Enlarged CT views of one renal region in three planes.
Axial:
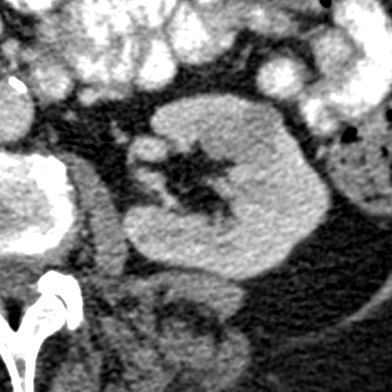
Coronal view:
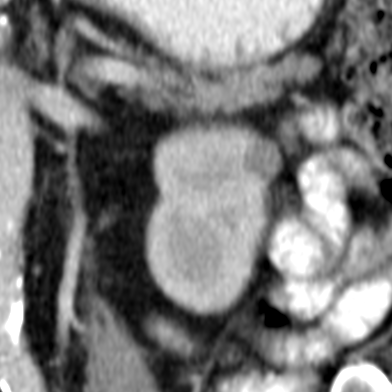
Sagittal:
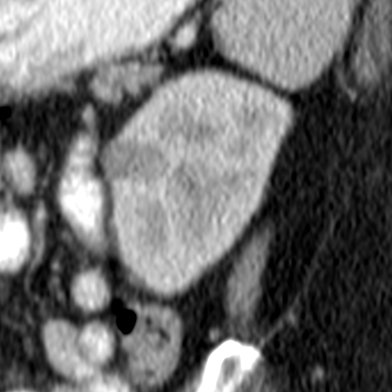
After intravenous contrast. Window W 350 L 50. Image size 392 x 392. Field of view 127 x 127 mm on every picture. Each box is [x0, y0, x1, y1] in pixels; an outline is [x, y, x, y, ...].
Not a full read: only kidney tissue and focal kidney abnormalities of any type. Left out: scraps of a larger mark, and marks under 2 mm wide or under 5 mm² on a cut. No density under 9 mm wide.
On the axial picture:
Left kidney tissue: outline [197, 95, 239, 95, 243, 99, 253, 102, 253, 106, 246, 111, 246, 118, 255, 127, 268, 129, 272, 125, 282, 123, 283, 128, 296, 141, 301, 155, 324, 183, 324, 187, 329, 194, 328, 214, 320, 222, 315, 232, 301, 239, 294, 246, 290, 254, 275, 269, 271, 269, 255, 278, 228, 278, 188, 264, 164, 264, 162, 262, 155, 262, 149, 258, 143, 257, 134, 248, 134, 245, 127, 238, 125, 232, 125, 215, 137, 205, 142, 207, 172, 209, 179, 214, 197, 214, 211, 225, 220, 225, 225, 228, 235, 223, 235, 218, 232, 214, 232, 203, 237, 194, 239, 184, 230, 177, 232, 161, 226, 157, 210, 157, 207, 153, 207, 149, 197, 141, 185, 143, 181, 139, 166, 138, 152, 125, 152, 117, 159, 107, 174, 102, 180, 102, 184, 97, 195, 97], at the level of its middle third.
The left kidney has a focal abnormality of 12 mm, anterior part, at [244, 102, 285, 131].
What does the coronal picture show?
Left kidney tissue: outline [211, 127, 244, 127, 260, 139, 261, 142, 252, 151, 250, 158, 246, 161, 246, 165, 249, 171, 268, 178, 268, 216, 255, 262, 242, 292, 229, 309, 216, 314, 202, 314, 171, 298, 159, 285, 148, 262, 148, 234, 151, 225, 151, 217, 160, 195, 154, 165, 158, 151, 164, 140, 171, 135, 186, 130, 206, 129].
The left kidney has a focal abnormality of 12 mm, lateral part, at [243, 140, 283, 179].
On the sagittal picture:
Left kidney tissue: outline [204, 72, 218, 72, 251, 84, 264, 86, 289, 105, 289, 129, 271, 169, 264, 192, 235, 244, 213, 265, 203, 270, 200, 276, 183, 291, 177, 293, 149, 291, 140, 285, 123, 263, 118, 240, 113, 229, 111, 219, 111, 178, 123, 175, 128, 167, 128, 162, 122, 155, 122, 151, 117, 143, 117, 137, 141, 109, 170, 82, 190, 74].
The left kidney has a focal abnormality of 12 mm, anterior part, at [100, 140, 131, 179].
The focal abnormality at [244, 102, 285, 131] (axial), [243, 140, 283, 179] (coronal) and [100, 140, 131, 179] (sagittal) is one and the same: left kidney, anterior part, at the junction of the lower third and middle third, transverse 12 mm, AP 9 mm, craniocaudal 11 mm.